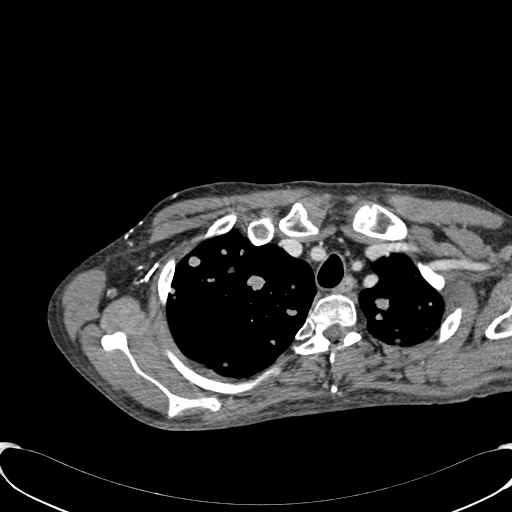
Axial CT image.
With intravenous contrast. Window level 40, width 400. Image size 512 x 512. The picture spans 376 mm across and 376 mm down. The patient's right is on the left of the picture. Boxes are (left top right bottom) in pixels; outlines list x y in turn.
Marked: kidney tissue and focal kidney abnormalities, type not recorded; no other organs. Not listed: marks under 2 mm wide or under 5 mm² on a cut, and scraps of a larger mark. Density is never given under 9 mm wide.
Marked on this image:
This slice is about 23 cm above the level of the kidneys and shows no kidney.